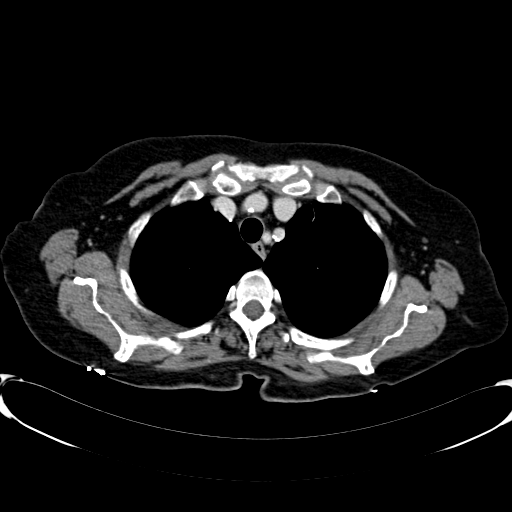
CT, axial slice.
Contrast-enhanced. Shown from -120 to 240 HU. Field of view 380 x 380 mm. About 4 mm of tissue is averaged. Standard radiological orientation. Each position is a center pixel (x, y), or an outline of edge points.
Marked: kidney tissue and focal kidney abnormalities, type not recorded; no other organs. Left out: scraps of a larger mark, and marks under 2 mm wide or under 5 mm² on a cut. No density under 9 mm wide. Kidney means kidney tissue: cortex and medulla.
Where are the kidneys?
No kidney is on this slice, which lies roughly 26 cm above the level of the kidney.
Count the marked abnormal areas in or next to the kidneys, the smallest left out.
None.